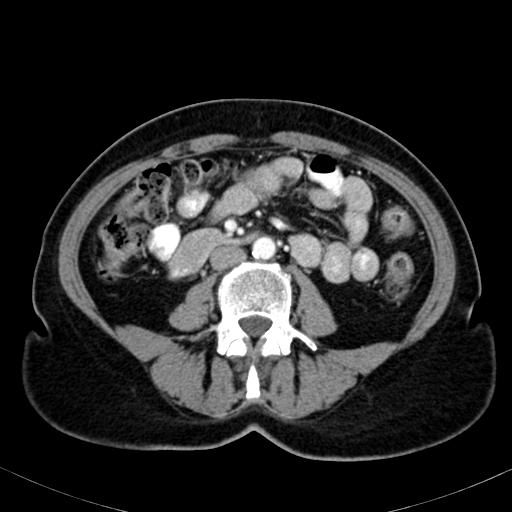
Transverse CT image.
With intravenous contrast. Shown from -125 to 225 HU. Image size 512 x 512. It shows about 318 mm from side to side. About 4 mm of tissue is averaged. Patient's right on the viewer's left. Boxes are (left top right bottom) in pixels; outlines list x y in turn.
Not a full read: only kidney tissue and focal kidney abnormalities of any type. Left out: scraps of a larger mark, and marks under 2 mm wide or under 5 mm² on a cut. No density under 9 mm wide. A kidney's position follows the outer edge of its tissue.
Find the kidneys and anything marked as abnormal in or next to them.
This slice is less than 3 cm below the level of the kidneys and shows no kidney.